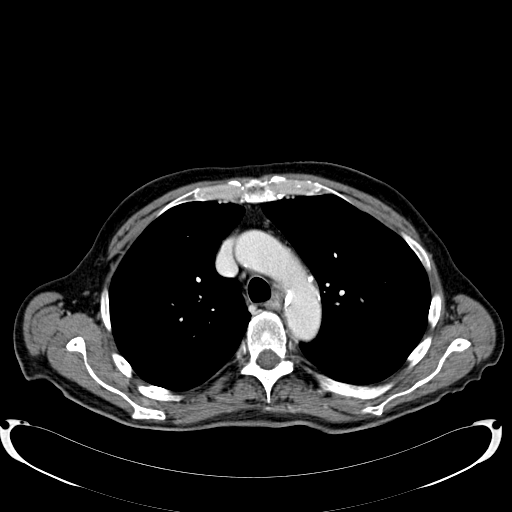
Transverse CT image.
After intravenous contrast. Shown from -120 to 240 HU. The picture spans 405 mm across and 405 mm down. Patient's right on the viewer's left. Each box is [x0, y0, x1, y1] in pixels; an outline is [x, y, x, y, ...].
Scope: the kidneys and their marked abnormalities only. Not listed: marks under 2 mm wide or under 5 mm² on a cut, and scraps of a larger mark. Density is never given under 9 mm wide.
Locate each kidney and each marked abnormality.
No kidney is on this slice, which lies about 21 cm above the level of the kidney.